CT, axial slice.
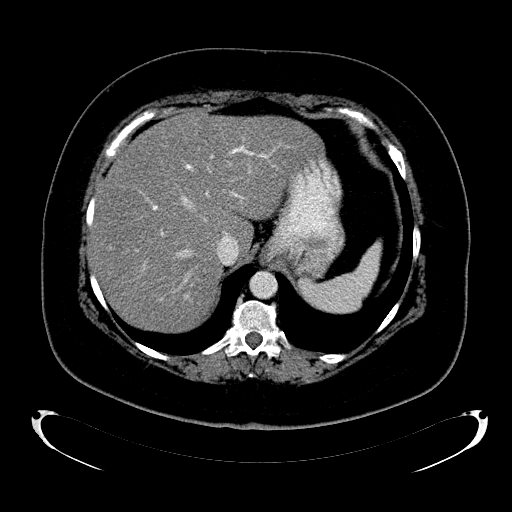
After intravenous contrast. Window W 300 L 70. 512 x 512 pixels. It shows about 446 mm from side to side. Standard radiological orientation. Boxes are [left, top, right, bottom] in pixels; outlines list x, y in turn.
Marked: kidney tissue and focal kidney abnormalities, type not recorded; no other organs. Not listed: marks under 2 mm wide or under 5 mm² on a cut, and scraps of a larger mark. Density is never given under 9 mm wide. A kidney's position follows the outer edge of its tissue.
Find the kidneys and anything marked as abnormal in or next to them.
This slice is roughly 4 cm above the level of the kidneys and shows no kidney.